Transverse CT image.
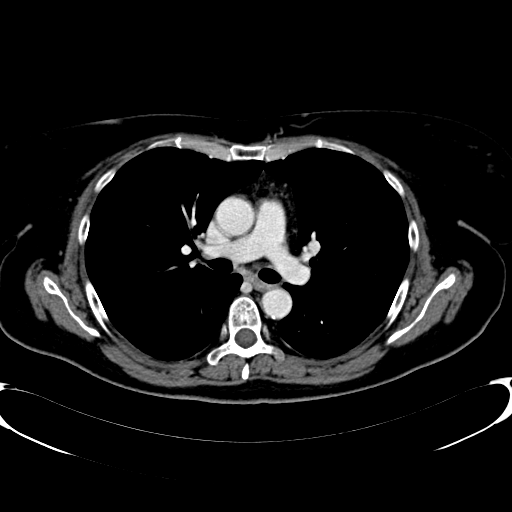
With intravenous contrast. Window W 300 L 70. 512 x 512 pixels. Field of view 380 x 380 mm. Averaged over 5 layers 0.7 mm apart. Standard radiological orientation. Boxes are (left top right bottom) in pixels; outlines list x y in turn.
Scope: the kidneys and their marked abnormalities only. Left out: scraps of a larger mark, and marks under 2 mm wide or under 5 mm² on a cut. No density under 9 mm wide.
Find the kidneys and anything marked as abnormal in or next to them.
This slice is about 16 cm above the level of the kidney and shows no kidney.